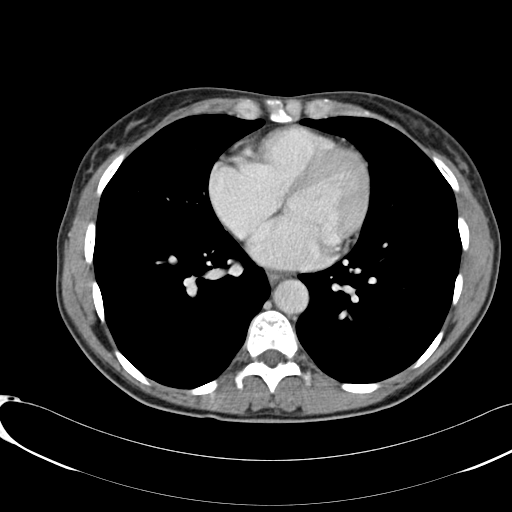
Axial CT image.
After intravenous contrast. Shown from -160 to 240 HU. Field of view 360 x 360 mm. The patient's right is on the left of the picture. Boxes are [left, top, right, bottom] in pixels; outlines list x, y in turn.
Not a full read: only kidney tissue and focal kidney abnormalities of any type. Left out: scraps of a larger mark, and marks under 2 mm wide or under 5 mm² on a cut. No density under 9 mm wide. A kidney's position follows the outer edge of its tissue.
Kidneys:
The slice lies above the level of the kidneys, by roughly 7 cm; no kidney tissue is cut.